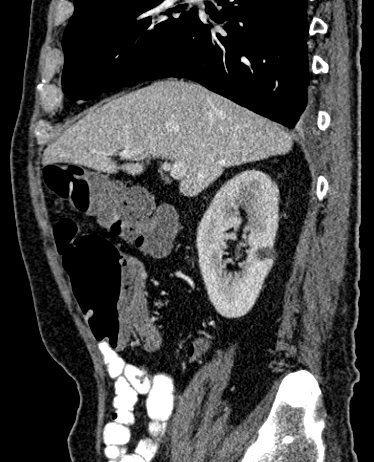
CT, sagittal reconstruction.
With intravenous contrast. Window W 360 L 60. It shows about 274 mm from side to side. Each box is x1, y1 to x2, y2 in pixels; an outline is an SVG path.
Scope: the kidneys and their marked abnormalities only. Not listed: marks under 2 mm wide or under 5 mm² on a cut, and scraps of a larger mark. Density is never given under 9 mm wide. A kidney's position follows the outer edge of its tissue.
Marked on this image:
Right kidney tissue: outline M244 171H262L275 182L278 189L279 221L273 248L268 246L261 247L258 248L255 252L254 258L256 260L264 261L267 259H272V264L271 269L263 283L261 293L256 300L254 306L249 310L248 313L241 317H224L218 312L209 297L199 264V253L195 241L198 225L216 194L224 184Z.
- 16 by 12 mm focal abnormality of the right kidney, posterior interpolar region, at x1=253 y1=245 x2=277 y2=262; average density 10 HU, darker than the nearby kidney tissue (about 135 HU).